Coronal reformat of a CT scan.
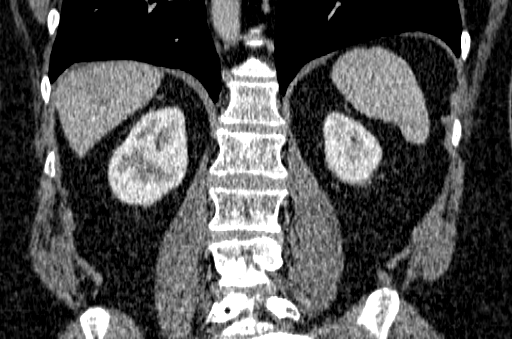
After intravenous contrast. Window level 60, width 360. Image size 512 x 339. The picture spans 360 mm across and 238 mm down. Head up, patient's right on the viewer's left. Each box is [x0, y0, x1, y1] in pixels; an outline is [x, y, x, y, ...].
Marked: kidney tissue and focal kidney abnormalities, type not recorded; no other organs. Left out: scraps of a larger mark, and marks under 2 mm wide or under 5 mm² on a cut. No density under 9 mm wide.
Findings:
Right kidney [107, 105, 188, 209]. The left renal parenchyma is at [322, 109, 385, 185].
No focal abnormality is marked in either kidney on this image.